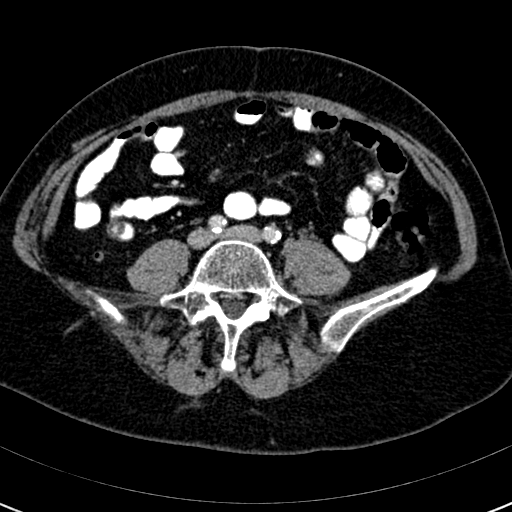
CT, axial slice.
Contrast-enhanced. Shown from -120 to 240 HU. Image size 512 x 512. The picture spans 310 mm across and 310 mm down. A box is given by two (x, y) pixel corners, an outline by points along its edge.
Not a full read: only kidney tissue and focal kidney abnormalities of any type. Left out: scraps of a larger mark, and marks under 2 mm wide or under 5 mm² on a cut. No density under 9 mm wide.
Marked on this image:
This slice is roughly 6 cm below the level of the kidneys and shows no kidney.